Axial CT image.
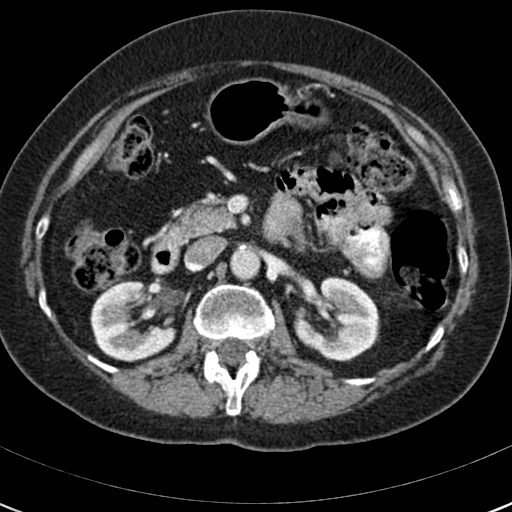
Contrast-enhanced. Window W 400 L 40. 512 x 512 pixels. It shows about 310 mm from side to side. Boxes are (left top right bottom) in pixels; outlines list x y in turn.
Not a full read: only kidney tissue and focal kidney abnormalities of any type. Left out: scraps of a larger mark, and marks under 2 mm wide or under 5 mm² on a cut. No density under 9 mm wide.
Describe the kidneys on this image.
The right renal parenchyma is at (89 279 178 362); the slice crosses its interpolar region. Left kidney tissue: (293 276 380 363), cut through its interpolar region.
No focal abnormality is recorded in either kidney on this cut.